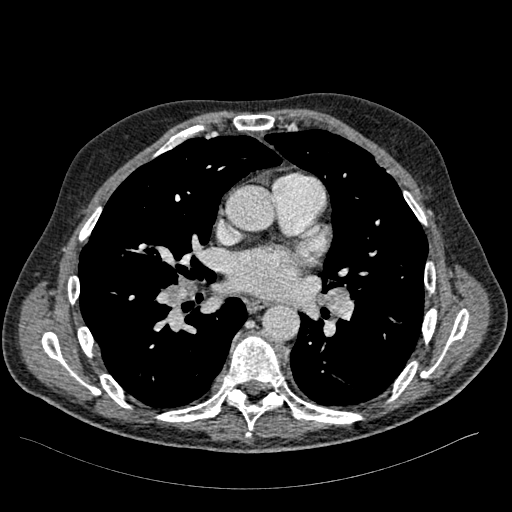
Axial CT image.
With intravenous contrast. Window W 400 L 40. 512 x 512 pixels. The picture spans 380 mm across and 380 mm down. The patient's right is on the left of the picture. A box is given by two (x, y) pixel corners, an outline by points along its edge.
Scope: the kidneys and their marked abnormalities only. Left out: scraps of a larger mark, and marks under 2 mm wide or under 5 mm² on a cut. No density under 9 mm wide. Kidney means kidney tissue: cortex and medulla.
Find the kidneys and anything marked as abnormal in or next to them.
No kidney is on this slice, which lies about 13 cm above the level of the kidneys.